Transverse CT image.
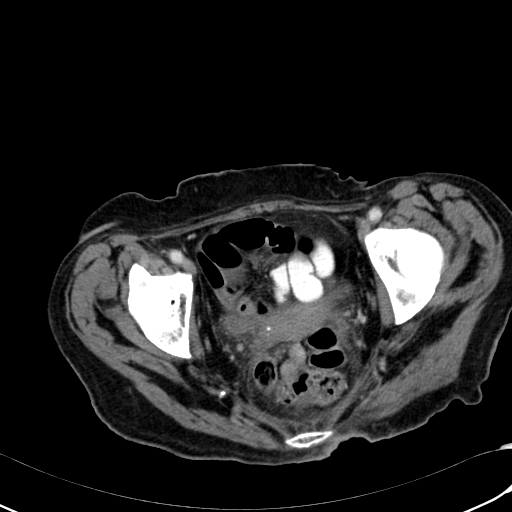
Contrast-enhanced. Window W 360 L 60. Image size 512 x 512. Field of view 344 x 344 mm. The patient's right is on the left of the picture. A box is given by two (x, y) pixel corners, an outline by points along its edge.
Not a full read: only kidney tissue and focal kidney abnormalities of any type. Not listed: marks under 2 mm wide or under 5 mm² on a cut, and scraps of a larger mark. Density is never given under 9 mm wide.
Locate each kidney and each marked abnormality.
The slice lies below the level of the kidneys, by roughly 14 cm; no kidney tissue is cut.